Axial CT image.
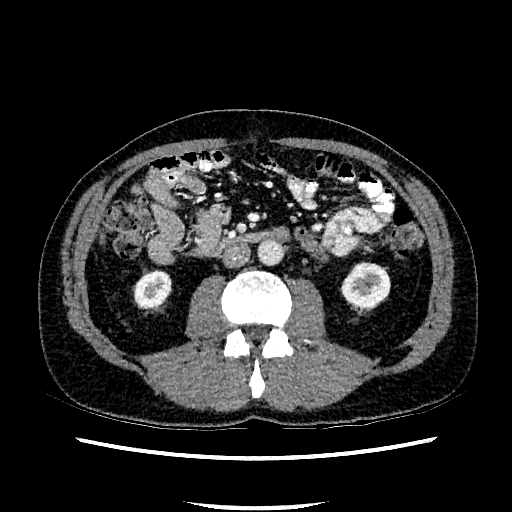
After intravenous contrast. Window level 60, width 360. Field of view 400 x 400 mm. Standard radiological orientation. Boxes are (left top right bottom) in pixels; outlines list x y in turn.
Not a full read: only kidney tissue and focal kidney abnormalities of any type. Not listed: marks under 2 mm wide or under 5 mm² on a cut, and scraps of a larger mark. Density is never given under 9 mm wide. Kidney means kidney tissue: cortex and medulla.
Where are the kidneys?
Right kidney (132 268 174 312), at the level of its lower third. The left renal parenchyma is at (340 260 392 312), at the level of its lower third.
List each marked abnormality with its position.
No abnormality is recorded in either kidney on this cut.